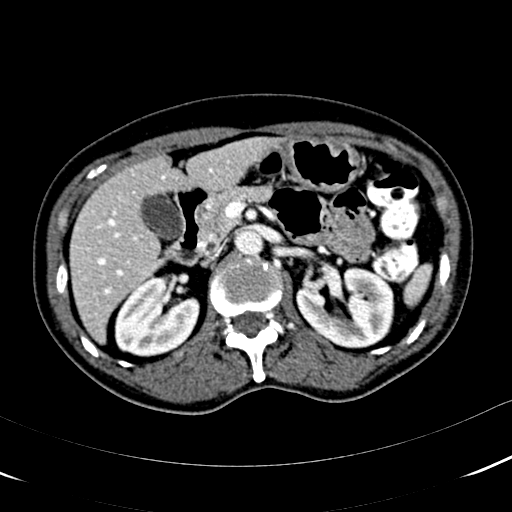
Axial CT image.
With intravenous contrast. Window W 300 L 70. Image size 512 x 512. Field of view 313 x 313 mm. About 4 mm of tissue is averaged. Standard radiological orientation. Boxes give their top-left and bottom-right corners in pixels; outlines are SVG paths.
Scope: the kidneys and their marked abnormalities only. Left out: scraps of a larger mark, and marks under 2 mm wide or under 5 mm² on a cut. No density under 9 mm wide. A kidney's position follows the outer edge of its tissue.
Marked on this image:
Right kidney tissue: outline M160 278H165V292L164 295L158 301V302L162 306L161 314L164 316L178 304L189 299L196 300L199 305V316L195 327L181 344L166 353L156 356H138L123 352L118 347L115 338V322L117 320L120 310L131 294L138 287L150 280Z; the slice crosses its mid portion. Left kidney tissue: outline M350 268H360L361 270H366L367 272L373 273L374 275L380 276L388 283L389 287L393 291V321L391 322V327L389 328L388 334L385 335L383 339L379 340L376 344L369 345L368 347L346 348L342 347L341 345L334 344L331 340L327 339L326 336L322 334L320 330H317L315 327H312L306 321V318L299 311L298 302L296 301V293L301 289L316 291L317 293L321 294L324 298V308L331 317H337L338 319H344L345 321H351L352 315L350 314V310L348 309V303L350 302V292L348 291L347 286L345 285V272Z, at the level of its mid portion.
No focal abnormality is marked in either kidney on this image.